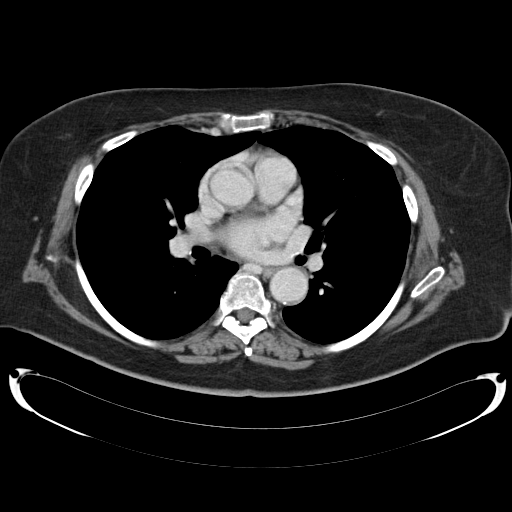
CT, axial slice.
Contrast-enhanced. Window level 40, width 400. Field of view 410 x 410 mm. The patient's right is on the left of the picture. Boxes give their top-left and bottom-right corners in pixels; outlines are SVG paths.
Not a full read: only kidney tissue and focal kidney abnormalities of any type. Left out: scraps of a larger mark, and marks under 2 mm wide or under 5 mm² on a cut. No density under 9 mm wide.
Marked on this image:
This slice is roughly 19 cm above the level of the kidney and shows no kidney.